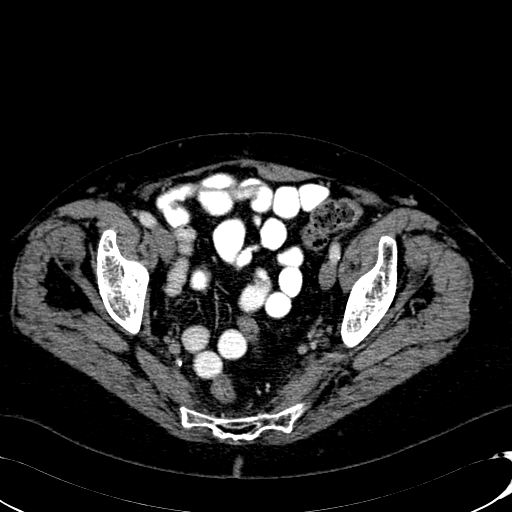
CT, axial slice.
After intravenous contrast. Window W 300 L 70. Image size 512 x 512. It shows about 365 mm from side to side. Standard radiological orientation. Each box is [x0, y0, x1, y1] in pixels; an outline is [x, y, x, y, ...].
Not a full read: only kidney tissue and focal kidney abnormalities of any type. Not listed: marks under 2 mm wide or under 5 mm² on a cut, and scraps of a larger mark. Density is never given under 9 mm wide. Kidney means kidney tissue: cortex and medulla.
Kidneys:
No kidney is on this slice, which lies about 10 cm below the level of the kidneys.